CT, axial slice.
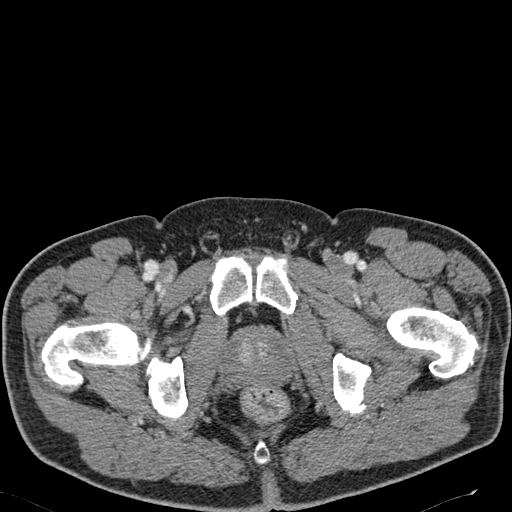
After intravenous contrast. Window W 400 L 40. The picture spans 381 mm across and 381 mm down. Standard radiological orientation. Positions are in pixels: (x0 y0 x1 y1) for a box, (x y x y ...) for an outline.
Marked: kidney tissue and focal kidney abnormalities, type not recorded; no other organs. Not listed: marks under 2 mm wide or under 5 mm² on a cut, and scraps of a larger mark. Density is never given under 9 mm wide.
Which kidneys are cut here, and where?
This slice is roughly 22 cm below the level of the kidneys and shows no kidney.
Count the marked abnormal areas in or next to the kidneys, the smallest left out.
None.